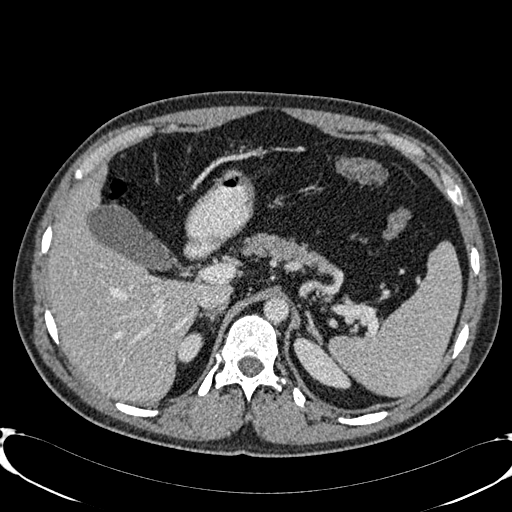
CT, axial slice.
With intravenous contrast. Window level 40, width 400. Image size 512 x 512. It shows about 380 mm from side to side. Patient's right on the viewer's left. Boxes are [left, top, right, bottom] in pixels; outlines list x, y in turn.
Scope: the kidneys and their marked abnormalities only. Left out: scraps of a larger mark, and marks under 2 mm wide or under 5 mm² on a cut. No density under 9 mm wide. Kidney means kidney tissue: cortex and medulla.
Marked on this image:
Right kidney tissue: outline [191, 335, 198, 335, 201, 338, 201, 344, 198, 347, 197, 353, 193, 357, 182, 358, 181, 357, 182, 346, 185, 343, 187, 338, 190, 337], cut through its upper pole. Left kidney tissue: outline [299, 340, 309, 341, 312, 344, 319, 346, 322, 349, 322, 351, 340, 369, 342, 374, 348, 380, 348, 385, 345, 388, 333, 387, 332, 385, 321, 383, 320, 381, 311, 376, 306, 371, 305, 367, 300, 362, 298, 355, 296, 354, 295, 346, 296, 342], at the level of its upper pole.
No focal lesion is recorded in either kidney on this cut.